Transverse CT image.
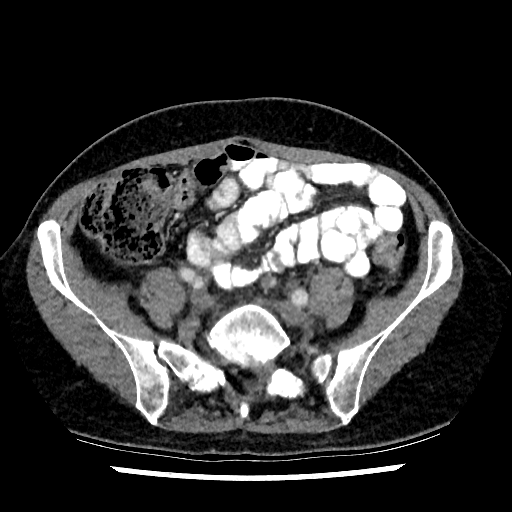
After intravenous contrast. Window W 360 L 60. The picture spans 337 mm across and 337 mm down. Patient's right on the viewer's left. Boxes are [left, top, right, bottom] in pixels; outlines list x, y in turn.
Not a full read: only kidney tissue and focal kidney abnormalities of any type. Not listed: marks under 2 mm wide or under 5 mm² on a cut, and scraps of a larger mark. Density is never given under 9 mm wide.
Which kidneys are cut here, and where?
No kidney is on this slice, which lies roughly 6 cm below the level of the kidneys.
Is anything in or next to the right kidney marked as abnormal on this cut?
No.
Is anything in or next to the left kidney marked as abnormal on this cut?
No.